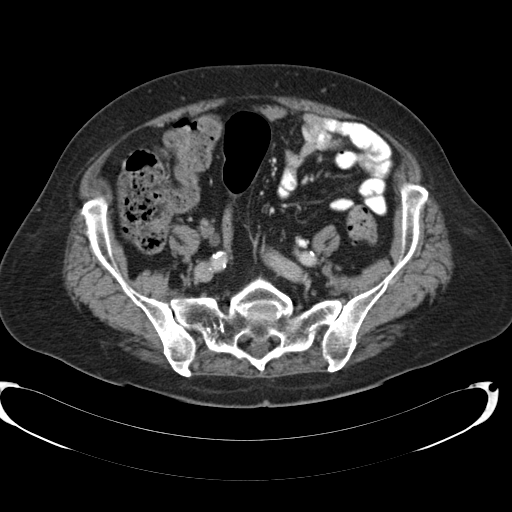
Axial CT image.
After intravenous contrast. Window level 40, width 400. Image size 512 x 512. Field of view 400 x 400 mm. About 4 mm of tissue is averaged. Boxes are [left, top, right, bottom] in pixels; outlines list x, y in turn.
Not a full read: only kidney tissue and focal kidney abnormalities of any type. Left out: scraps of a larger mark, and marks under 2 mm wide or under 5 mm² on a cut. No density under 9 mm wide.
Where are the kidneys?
No kidney is on this slice, which lies about 4 cm below the level of the kidneys.
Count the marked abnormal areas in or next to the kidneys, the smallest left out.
None.